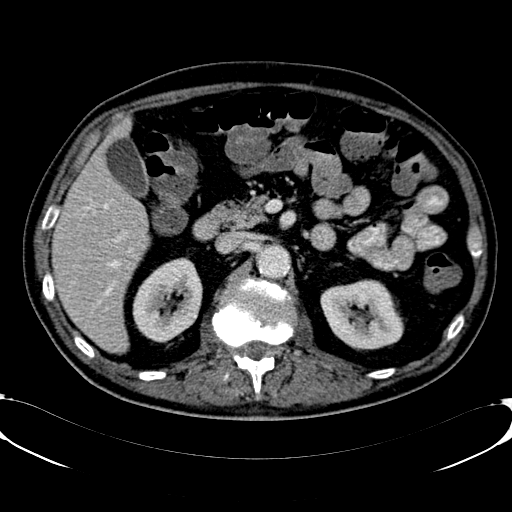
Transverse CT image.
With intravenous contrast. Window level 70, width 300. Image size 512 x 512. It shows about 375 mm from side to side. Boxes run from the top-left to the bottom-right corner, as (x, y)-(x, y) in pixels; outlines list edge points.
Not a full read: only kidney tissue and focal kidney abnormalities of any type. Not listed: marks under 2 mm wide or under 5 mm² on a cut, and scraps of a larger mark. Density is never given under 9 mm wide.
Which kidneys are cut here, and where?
Right kidney tissue: outline (177, 259) (186, 259) (194, 265) (200, 277) (203, 287) (201, 306) (195, 323) (189, 329) (167, 341) (157, 342) (146, 337) (137, 328) (134, 322) (134, 301) (139, 288) (148, 277) (163, 265). Left kidney tissue: outline (372, 280) (379, 282) (386, 287) (393, 300) (394, 306) (401, 317) (404, 328) (402, 337) (397, 342) (391, 345) (371, 350) (359, 350) (349, 346) (340, 340) (333, 332) (324, 315) (321, 306) (321, 297) (325, 292) (334, 287) (350, 285) (360, 281).
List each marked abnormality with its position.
No focal abnormality is recorded in either kidney on this cut.